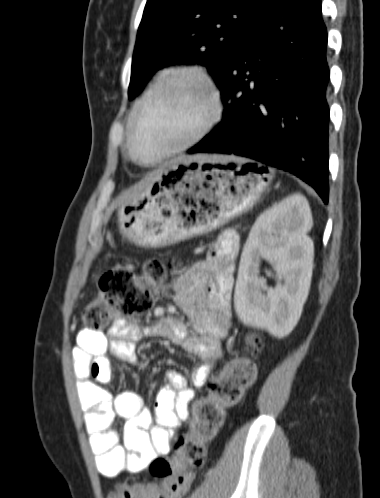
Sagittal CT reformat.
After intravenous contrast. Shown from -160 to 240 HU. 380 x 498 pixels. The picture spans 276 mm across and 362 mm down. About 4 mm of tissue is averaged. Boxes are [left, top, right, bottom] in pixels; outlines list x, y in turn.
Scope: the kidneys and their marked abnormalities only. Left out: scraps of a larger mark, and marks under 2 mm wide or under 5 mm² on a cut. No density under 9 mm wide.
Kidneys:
Left kidney [232, 191, 316, 341].
The left kidney shows no marked focal lesion here.